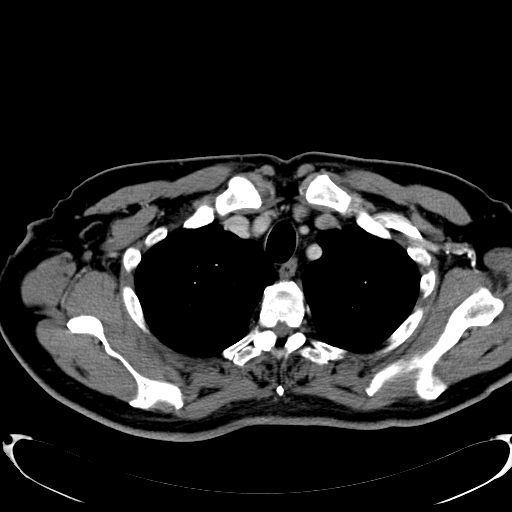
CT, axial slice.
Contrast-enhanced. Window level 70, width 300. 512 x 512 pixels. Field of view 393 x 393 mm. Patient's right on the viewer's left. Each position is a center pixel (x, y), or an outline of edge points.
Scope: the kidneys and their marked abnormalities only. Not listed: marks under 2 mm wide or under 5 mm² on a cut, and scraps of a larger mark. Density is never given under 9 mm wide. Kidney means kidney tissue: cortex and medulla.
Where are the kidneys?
The slice lies above the level of the kidneys, by about 26 cm; no kidney tissue is cut.
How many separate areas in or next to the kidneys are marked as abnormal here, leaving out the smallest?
None.